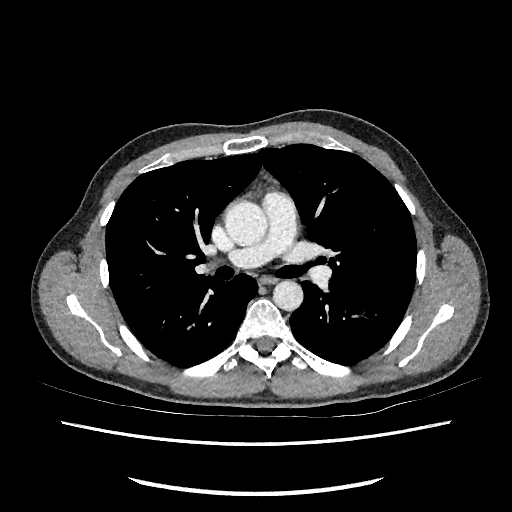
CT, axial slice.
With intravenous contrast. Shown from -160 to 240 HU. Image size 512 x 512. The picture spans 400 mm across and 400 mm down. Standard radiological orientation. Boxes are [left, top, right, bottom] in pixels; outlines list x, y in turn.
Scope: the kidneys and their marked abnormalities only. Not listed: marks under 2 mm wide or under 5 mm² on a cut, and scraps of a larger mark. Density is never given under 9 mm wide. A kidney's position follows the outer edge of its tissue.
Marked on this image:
No kidney is on this slice, which lies about 17 cm above the level of the kidneys.